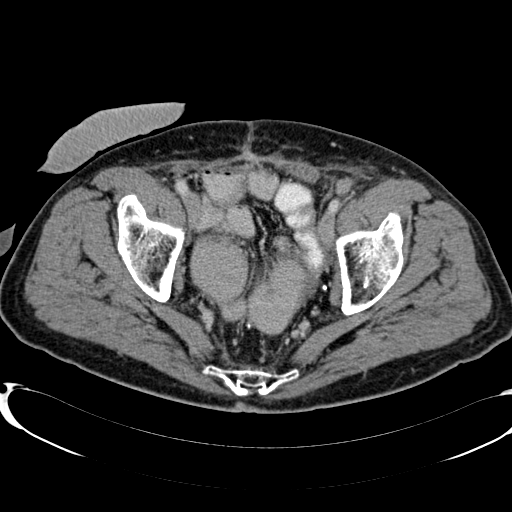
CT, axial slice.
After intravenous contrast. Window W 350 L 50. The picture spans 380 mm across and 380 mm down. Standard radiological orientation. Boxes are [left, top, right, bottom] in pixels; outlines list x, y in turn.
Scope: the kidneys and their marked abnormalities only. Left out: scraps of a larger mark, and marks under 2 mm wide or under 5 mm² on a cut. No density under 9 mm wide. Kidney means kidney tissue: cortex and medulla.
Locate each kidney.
No kidney is on this slice, which lies about 12 cm below the level of the kidney.
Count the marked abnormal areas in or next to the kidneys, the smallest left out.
None.